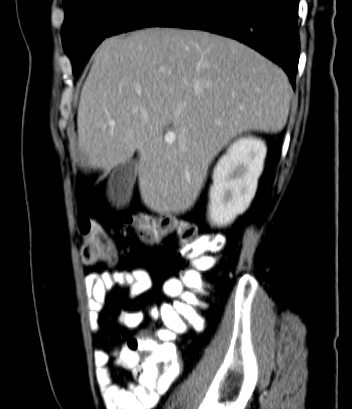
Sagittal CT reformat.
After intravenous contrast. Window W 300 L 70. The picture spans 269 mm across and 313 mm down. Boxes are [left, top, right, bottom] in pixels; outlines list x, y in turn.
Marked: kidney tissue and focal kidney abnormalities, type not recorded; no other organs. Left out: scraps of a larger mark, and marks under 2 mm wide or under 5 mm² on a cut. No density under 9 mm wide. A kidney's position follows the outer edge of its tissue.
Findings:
The right renal parenchyma is at [205, 135, 269, 229].
No focal abnormality is marked in the right kidney on this image.